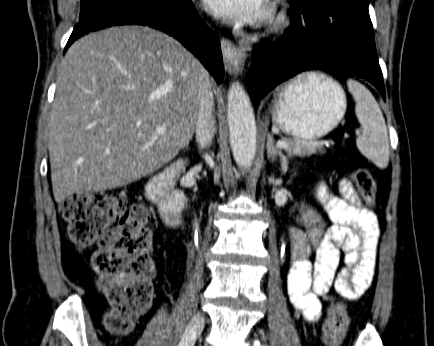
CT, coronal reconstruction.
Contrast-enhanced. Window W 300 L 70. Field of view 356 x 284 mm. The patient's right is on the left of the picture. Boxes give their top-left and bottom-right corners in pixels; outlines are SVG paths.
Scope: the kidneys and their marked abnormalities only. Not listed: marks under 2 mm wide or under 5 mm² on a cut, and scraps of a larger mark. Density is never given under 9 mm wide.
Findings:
Right kidney x1=158 y1=190 x2=188 y2=225. No left kidney on this image.
The right kidney shows no marked focal abnormality here.